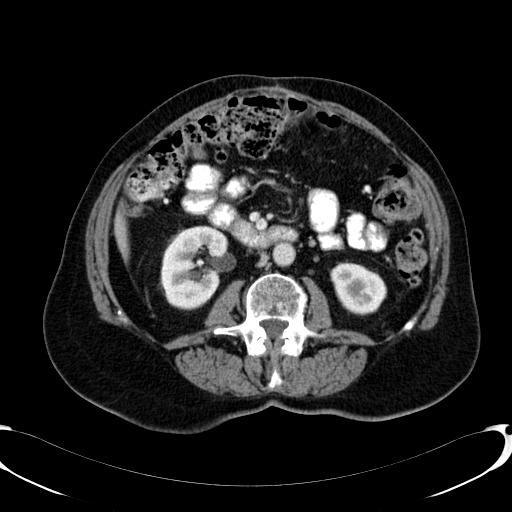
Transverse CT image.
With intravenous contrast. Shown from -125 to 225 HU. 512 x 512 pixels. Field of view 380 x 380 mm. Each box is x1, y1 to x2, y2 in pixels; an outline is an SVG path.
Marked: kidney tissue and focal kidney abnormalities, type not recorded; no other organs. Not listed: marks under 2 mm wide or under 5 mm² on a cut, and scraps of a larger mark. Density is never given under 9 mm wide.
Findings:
Right kidney tissue: outline M197 226H209L212 228H216V230H219L226 237L227 249L225 255L220 258H213L210 255L209 249L206 246L203 245L200 247L197 253L192 258V278L195 280H198L209 270L216 272L218 275L219 286L212 296V298L207 303L200 306L197 309H179L175 306H172L168 302L166 297L162 285V262L172 241L185 230Z; the slice crosses its middle third. Left kidney tissue: outline M341 263L362 265L369 271L375 272L383 279L385 287L387 288V294L385 295V298L381 303L379 309L369 314H356L352 313L342 305L341 301L338 299L337 293L335 292L333 281L331 280V269Z; the slice crosses its lower third.
No focal abnormality is recorded in either kidney on this cut.